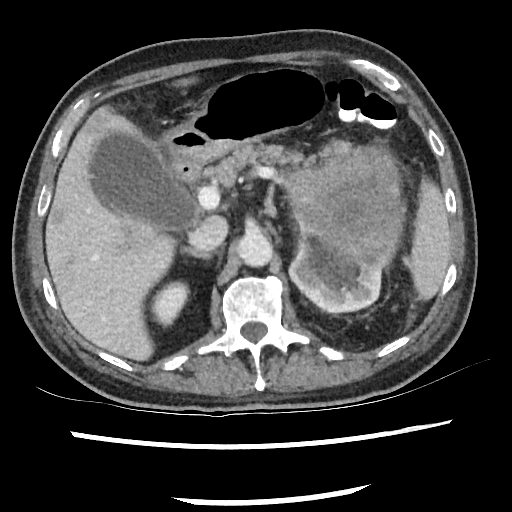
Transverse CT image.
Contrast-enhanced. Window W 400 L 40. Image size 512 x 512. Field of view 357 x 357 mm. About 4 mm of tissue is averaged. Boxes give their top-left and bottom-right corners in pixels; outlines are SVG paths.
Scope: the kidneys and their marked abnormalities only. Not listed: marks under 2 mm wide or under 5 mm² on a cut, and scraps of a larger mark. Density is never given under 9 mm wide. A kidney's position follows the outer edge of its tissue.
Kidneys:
Right kidney x1=150 y1=282 x2=190 y2=325, cut through its upper third. Left kidney tissue: outline M299 226L307 230L313 236L337 246L357 261L379 263L387 259L388 265L383 273V277L381 280V291L379 300L369 308L358 310L360 311L348 313H327L314 304L306 295L302 293L300 289L293 283L290 277V267L297 253L299 244Z.
The left kidney has a focal abnormality of 91 by 79 mm, outline M371 146H378L383 148L389 153L394 161L399 177L398 178L401 181V209L403 217L401 222L399 240L394 253L388 259L380 263L356 261L336 246L312 236L306 230L303 229L294 217L291 198L292 194L289 186V174L291 171L319 169L324 167L327 163L335 161Z; attenuation near 65 HU.
No focal abnormality is marked in the right kidney on this image.